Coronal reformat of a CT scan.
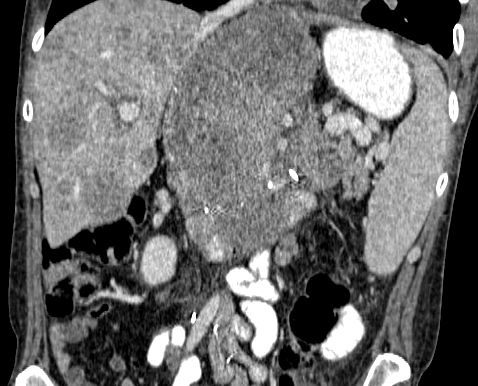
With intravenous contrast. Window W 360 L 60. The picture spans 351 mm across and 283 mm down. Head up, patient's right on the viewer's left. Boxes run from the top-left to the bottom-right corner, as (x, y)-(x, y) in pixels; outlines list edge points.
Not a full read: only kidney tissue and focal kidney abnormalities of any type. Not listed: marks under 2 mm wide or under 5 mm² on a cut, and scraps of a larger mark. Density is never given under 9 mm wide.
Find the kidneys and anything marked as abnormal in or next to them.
Right kidney tissue: outline (162, 237) (166, 237) (174, 242) (173, 244) (175, 247) (175, 267) (173, 269) (175, 273) (172, 274) (167, 279) (166, 282) (163, 282) (161, 284) (149, 284) (143, 276) (143, 260) (145, 258) (145, 253) (151, 241) (153, 239) (160, 239). The left kidney is not seen on this cut.
No abnormality is recorded in the right kidney on this cut.